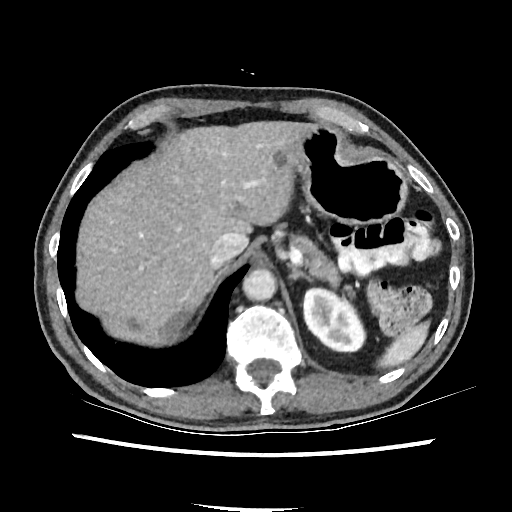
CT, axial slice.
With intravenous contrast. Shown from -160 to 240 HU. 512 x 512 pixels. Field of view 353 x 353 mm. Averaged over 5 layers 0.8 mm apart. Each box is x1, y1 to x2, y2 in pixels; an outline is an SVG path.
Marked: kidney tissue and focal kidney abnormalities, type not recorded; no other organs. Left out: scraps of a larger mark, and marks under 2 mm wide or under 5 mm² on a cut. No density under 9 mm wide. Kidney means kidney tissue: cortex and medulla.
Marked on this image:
No right kidney on this image. Left kidney x1=303 y1=287 x2=366 y2=354; the slice crosses its upper pole.